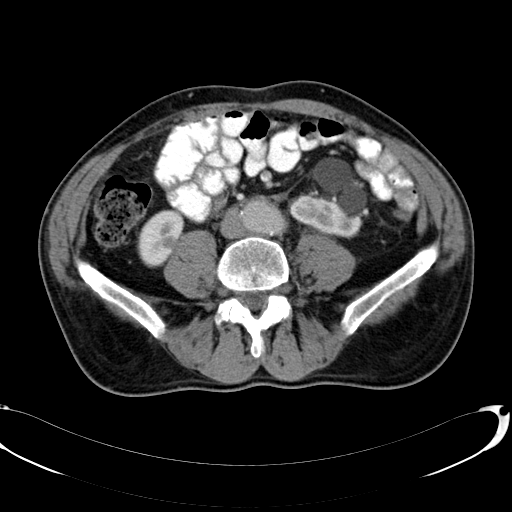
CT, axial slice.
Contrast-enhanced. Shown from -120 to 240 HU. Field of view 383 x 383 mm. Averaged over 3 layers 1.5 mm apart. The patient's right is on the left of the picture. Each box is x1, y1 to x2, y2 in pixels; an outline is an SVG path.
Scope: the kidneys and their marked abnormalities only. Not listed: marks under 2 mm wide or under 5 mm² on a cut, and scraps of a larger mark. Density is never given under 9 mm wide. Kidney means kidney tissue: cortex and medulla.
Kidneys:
Right kidney tissue: outline M162 211H172L173 213L179 214L183 218V231L177 240L176 238V239L169 237L164 242L165 247L171 248L172 250L171 255L168 256L166 261L160 266H148L140 257V233L142 232L143 227L146 225V223L154 215L161 213Z, cut through its lower pole. Left kidney tissue: x1=288 y1=195 x2=362 y2=240, at the level of its mid portion.
| Finding and side | Description | Size on this cut | Attenuation | Position |
|---|---|---|---|---|
| focal lesion, right kidney | posteromedial part | 10 by 9 mm | - | x1=163 y1=236 x2=177 y2=249 |
No focal lesion is recorded in the left kidney on this cut.